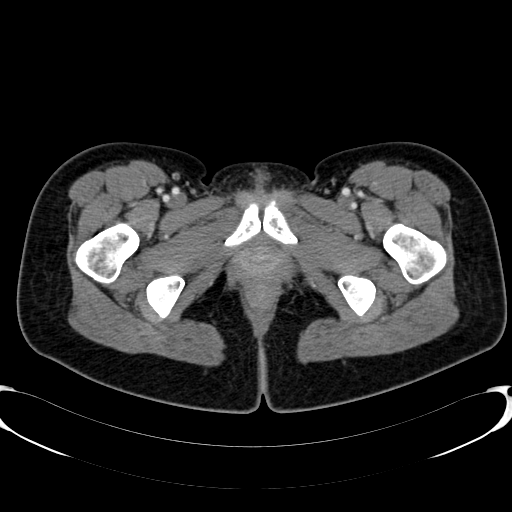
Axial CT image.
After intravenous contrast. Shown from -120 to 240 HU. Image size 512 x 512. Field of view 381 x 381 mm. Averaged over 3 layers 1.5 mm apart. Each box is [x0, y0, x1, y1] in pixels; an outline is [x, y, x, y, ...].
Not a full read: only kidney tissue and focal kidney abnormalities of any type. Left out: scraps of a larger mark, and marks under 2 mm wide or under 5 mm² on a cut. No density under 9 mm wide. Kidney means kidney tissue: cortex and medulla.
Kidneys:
No kidney is on this slice, which lies roughly 19 cm below the level of the kidneys.